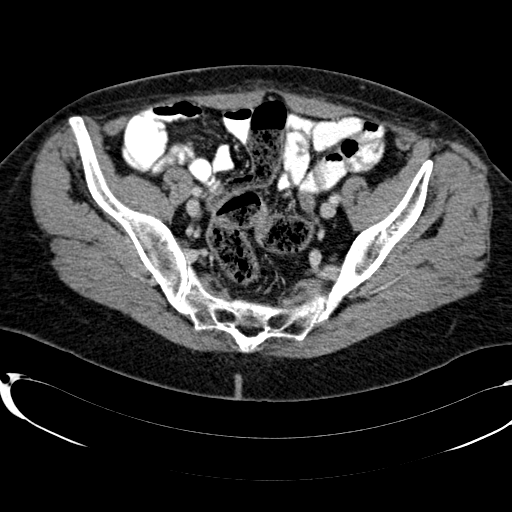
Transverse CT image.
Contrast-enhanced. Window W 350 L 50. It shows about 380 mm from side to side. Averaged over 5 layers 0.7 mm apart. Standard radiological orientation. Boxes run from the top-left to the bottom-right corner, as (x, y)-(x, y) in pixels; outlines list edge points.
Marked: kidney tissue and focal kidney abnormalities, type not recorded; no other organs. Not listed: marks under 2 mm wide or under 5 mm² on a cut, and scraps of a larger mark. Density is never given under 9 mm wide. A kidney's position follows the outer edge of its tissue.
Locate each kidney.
This slice is about 7 cm below the level of the kidneys and shows no kidney.
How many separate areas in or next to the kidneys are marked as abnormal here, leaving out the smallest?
None.